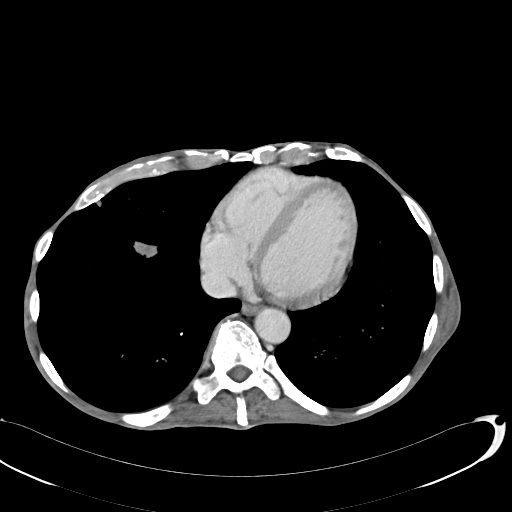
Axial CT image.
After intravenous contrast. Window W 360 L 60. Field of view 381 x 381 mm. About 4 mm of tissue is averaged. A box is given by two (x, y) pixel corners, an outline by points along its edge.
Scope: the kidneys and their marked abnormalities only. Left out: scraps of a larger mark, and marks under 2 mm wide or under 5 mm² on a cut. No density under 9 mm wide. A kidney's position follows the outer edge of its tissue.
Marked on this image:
This slice is about 12 cm above the level of the kidney and shows no kidney.